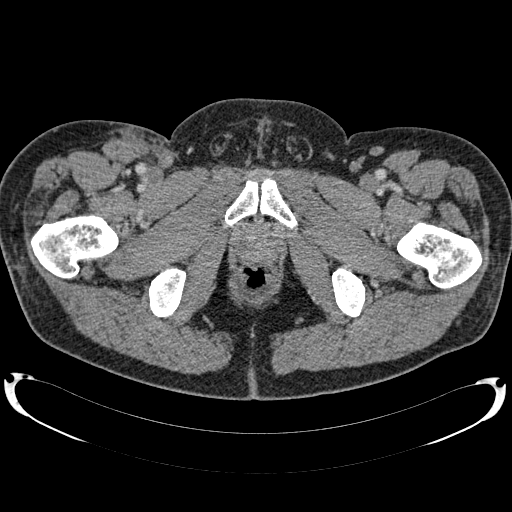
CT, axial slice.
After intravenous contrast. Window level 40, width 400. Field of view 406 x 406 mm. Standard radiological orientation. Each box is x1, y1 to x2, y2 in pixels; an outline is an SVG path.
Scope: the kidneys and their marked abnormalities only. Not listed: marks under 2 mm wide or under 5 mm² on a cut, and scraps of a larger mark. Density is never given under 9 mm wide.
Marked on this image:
The slice lies below the level of the kidneys, by roughly 22 cm; no kidney tissue is cut.